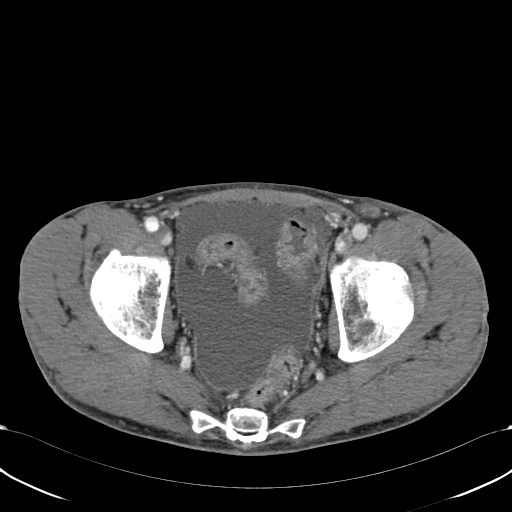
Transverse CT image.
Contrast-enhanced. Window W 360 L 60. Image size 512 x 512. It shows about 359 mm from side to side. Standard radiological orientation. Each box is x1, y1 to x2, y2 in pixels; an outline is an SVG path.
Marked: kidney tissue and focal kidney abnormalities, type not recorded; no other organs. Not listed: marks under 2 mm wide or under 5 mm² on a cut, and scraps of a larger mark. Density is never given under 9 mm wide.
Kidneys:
No kidney is on this slice, which lies roughly 12 cm below the level of the kidney.